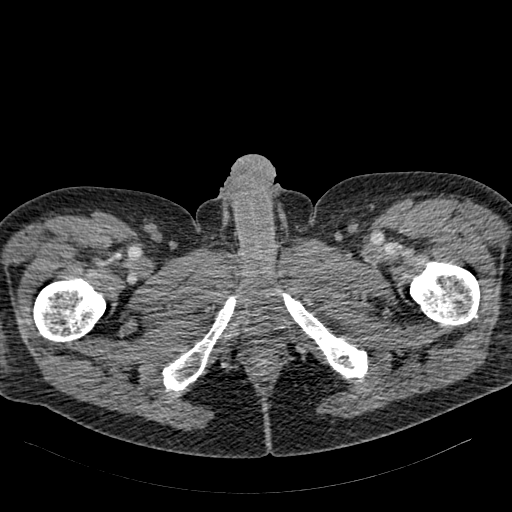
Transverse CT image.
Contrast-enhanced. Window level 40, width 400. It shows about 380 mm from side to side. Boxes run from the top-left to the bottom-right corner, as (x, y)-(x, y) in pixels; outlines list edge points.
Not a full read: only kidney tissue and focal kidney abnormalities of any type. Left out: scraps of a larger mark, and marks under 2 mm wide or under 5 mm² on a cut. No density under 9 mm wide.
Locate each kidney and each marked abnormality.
The slice lies below the level of the kidneys, by roughly 22 cm; no kidney tissue is cut.